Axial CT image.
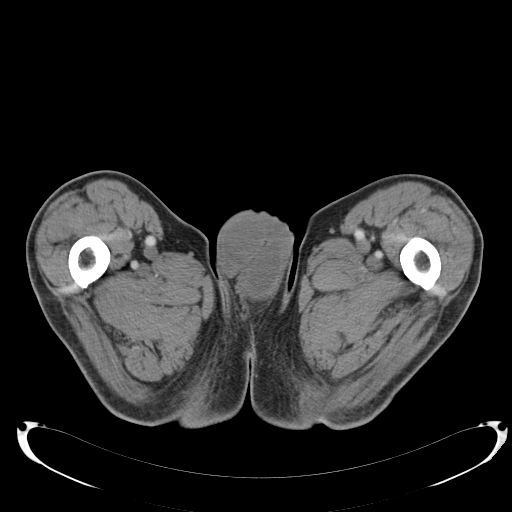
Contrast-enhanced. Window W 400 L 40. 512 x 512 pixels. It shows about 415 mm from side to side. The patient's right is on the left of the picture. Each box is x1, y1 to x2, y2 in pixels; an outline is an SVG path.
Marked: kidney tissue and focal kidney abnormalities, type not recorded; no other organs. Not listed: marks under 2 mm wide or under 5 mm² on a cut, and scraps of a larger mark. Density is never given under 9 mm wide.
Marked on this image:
This slice is about 27 cm below the level of the kidneys and shows no kidney.